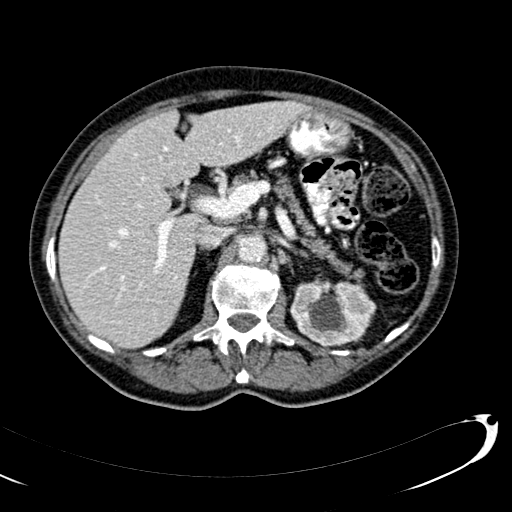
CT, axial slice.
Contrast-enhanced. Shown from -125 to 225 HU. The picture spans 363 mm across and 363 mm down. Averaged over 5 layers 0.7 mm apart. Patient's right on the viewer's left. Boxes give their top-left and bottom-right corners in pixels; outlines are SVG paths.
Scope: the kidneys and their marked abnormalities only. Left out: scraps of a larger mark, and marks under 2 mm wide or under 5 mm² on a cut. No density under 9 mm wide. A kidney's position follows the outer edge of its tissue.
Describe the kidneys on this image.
The right kidney ends at about this level. Left kidney tissue: x1=288 y1=279 x2=377 y2=348.
The left kidney shows no marked abnormality here.